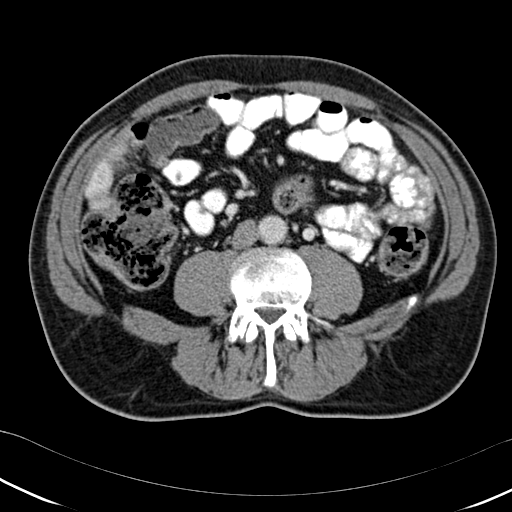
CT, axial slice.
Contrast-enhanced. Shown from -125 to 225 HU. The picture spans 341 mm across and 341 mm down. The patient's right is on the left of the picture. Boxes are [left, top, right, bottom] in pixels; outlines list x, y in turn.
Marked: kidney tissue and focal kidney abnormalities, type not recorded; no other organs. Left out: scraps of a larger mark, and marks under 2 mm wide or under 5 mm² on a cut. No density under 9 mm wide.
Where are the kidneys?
The slice lies below the level of the kidneys, by less than 3 cm; no kidney tissue is cut.
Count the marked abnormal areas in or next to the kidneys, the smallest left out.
None.